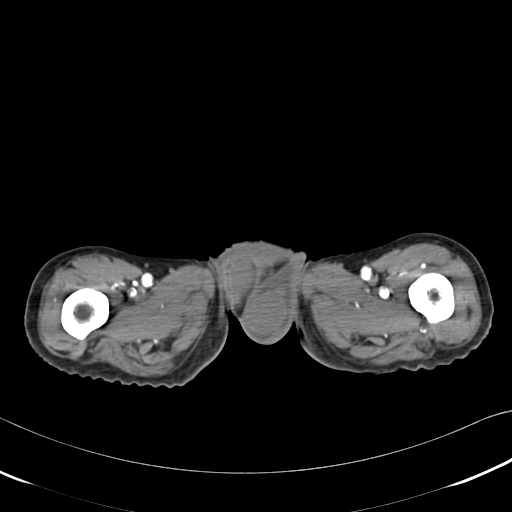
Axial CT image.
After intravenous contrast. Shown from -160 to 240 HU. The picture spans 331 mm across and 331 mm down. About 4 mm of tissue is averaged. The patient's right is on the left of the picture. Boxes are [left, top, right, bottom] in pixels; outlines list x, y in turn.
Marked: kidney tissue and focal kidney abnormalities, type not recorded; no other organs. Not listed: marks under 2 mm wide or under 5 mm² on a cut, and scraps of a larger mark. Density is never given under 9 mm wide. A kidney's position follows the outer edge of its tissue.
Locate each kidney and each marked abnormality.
This slice is roughly 28 cm below the level of the kidneys and shows no kidney.